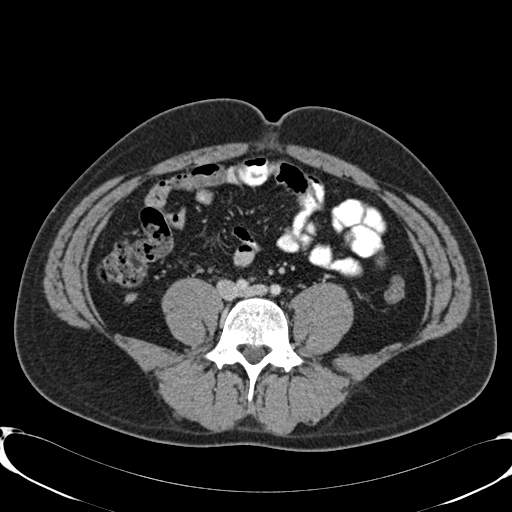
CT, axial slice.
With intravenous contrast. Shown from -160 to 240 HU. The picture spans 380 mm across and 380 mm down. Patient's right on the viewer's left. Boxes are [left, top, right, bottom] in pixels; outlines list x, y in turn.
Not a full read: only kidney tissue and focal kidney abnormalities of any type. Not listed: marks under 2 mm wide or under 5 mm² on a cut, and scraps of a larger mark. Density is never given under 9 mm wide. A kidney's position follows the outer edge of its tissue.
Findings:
The slice lies below the level of the kidneys, by about 7 cm; no kidney tissue is cut.